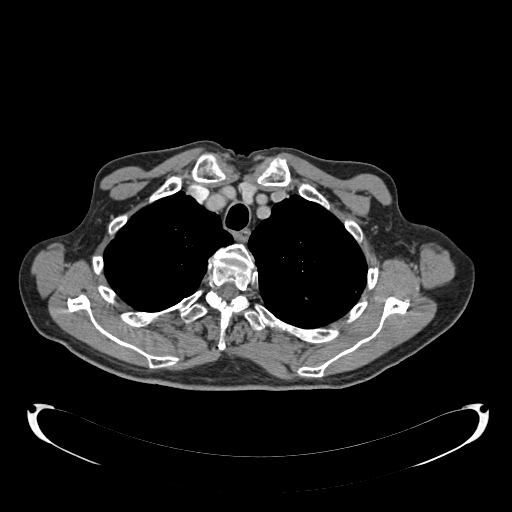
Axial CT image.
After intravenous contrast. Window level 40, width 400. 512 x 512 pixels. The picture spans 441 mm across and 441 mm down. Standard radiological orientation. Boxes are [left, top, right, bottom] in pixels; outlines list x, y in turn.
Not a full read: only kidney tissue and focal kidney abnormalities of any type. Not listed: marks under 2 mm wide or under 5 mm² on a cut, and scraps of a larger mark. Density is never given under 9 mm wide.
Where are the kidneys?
This slice is about 22 cm above the level of the kidneys and shows no kidney.
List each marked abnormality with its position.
None.